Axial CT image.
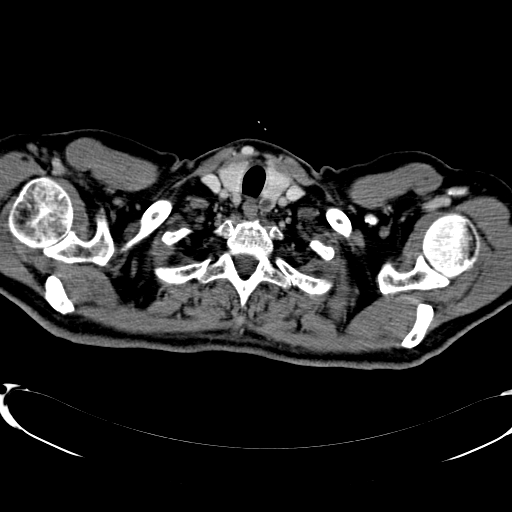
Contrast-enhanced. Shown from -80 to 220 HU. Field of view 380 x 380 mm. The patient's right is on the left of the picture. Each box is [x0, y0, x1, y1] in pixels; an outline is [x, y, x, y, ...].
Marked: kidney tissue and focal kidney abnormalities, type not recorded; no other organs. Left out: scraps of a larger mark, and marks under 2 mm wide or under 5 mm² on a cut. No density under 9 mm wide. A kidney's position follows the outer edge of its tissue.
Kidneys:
No kidney is on this slice, which lies roughly 32 cm above the level of the kidney.